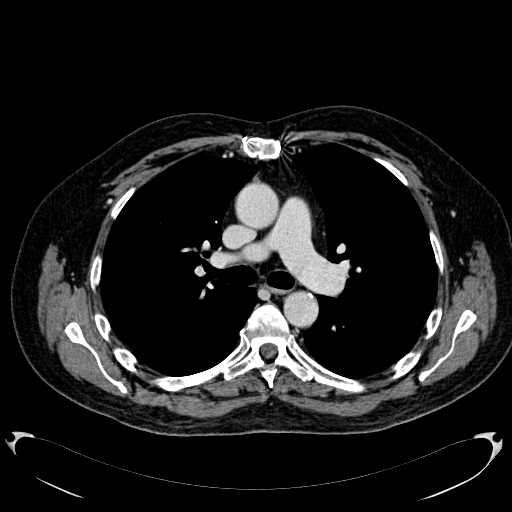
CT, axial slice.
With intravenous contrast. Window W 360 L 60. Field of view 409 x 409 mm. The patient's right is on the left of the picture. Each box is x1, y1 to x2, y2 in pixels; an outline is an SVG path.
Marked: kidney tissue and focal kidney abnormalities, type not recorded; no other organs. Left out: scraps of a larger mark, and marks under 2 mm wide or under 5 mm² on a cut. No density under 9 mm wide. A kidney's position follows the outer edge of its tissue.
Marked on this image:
This slice is about 14 cm above the level of the kidneys and shows no kidney.